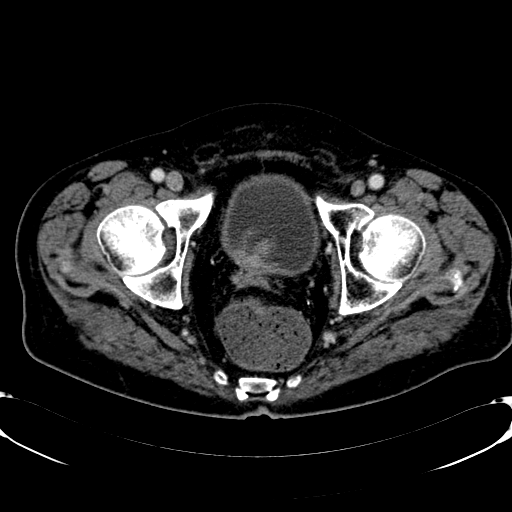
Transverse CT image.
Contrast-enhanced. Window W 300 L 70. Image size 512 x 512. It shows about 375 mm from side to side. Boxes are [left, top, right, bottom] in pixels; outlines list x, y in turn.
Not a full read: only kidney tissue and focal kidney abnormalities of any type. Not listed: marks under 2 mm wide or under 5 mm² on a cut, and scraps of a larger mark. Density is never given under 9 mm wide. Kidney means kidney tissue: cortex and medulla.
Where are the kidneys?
No kidney is on this slice, which lies roughly 17 cm below the level of the kidneys.
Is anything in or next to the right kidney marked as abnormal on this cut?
No.
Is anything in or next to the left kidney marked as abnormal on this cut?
No.